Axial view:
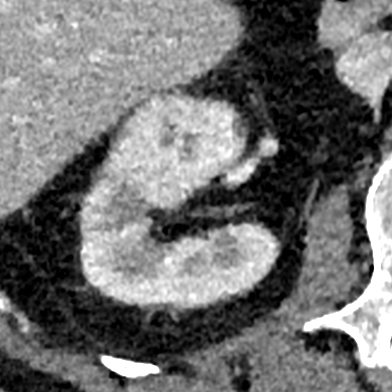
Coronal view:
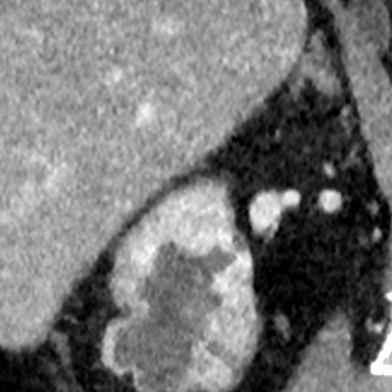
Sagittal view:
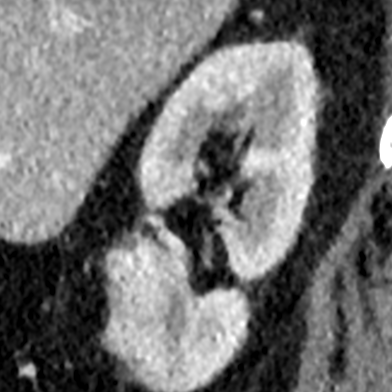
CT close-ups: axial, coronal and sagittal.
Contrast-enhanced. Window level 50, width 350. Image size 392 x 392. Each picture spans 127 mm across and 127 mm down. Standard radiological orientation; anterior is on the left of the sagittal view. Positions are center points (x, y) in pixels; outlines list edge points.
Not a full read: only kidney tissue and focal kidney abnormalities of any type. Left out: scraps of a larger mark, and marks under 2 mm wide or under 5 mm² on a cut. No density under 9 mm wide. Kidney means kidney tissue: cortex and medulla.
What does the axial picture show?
Right kidney tissue: outline (165, 96) (186, 96) (200, 101) (201, 104) (205, 106) (225, 106) (232, 108) (237, 116) (235, 121) (235, 131) (242, 135) (242, 150) (237, 153) (237, 160) (230, 167) (230, 170) (215, 173) (208, 182) (203, 185) (194, 185) (190, 179) (189, 191) (176, 200) (174, 204) (168, 204) (164, 207) (149, 207) (146, 210) (148, 236) (159, 243) (162, 248) (167, 248) (170, 243) (177, 243) (183, 238) (206, 238) (211, 231) (221, 231) (231, 226) (258, 226) (266, 229) (276, 240) (276, 258) (271, 262) (266, 274) (260, 277) (257, 282) (251, 286) (239, 289) (237, 293) (232, 296) (214, 298) (210, 303) (201, 306) (190, 306) (188, 308) (178, 308) (176, 306) (140, 306) (136, 303) (127, 303) (126, 300) (122, 298) (105, 296) (100, 289) (88, 281) (88, 275) (83, 271) (83, 262) (80, 257) (80, 246) (83, 241) (83, 233) (80, 228) (80, 212) (83, 207) (83, 198) (87, 196) (93, 183) (97, 181) (105, 157) (109, 155) (117, 135) (120, 134) (126, 126) (126, 121) (129, 120) (139, 108) (144, 108) (149, 101), at the level of its interpolar region.
- Right renal abnormality, at center (167, 140); only its edge is cut here.
- Abnormality of the right kidney, anteromedial part, 0.6 x 0.4 cm, at center (241, 126).
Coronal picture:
Right kidney tissue: outline (205, 184) (218, 186) (224, 190) (232, 218) (235, 244) (239, 248) (246, 250) (253, 262) (255, 269) (253, 292) (257, 306) (252, 316) (252, 322) (254, 327) (259, 331) (259, 336) (256, 344) (245, 357) (244, 364) (234, 383) (219, 389) (196, 389) (187, 391) (179, 381) (189, 375) (204, 372) (206, 369) (206, 367) (194, 358) (192, 352) (200, 332) (206, 324) (207, 314) (219, 305) (219, 297) (209, 291) (209, 286) (213, 280) (211, 275) (223, 268) (230, 261) (229, 257) (216, 249) (212, 250) (206, 255) (198, 256) (175, 246) (168, 244) (164, 245) (161, 248) (152, 273) (146, 279) (145, 288) (141, 293) (141, 297) (148, 304) (147, 311) (131, 326) (122, 328) (116, 336) (115, 357) (120, 364) (119, 367) (111, 367) (109, 365) (105, 355) (104, 339) (107, 327) (113, 322) (117, 314) (114, 263) (117, 253) (125, 240) (161, 203) (180, 192).
Right renal abnormality, outline (165, 244) (179, 247) (200, 256) (217, 249) (229, 256) (230, 262) (212, 275) (213, 281) (209, 289) (213, 294) (220, 297) (219, 306) (207, 315) (206, 325) (192, 353) (192, 354) (206, 366) (206, 371) (190, 375) (179, 381) (184, 389) (182, 391) (144, 391) (141, 377) (137, 373) (122, 370) (115, 358) (114, 349) (116, 346) (116, 335) (119, 329) (131, 325) (148, 307) (148, 305) (141, 298) (141, 292) (145, 287) (146, 277) (152, 272) (160, 249); cut off by the picture's edge.
0.6 x 0.4 cm abnormality of the right kidney, medial part, at center (241, 241).
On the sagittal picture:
Right kidney tissue: outline (276, 36) (297, 37) (303, 43) (309, 56) (312, 73) (315, 78) (317, 90) (315, 105) (315, 140) (313, 145) (311, 184) (306, 208) (296, 234) (289, 244) (286, 253) (271, 274) (249, 298) (246, 328) (232, 358) (209, 382) (191, 391) (162, 391) (134, 378) (110, 337) (109, 330) (114, 318) (110, 265) (111, 253) (116, 248) (129, 249) (133, 247) (137, 241) (147, 241) (151, 245) (152, 253) (155, 256) (188, 267) (192, 270) (197, 292) (201, 297) (206, 297) (218, 289) (227, 278) (231, 269) (226, 241) (221, 234) (221, 227) (229, 215) (239, 211) (242, 200) (249, 187) (249, 182) (242, 174) (242, 165) (251, 149) (253, 134) (249, 128) (241, 124) (236, 115) (231, 114) (221, 117) (200, 145) (194, 172) (162, 186) (157, 191) (147, 191) (140, 183) (140, 164) (144, 145) (149, 139) (152, 128) (164, 106) (185, 79) (210, 55) (217, 53) (230, 44) (249, 41) (253, 37).
- The right kidney has an abnormality of 0.6 x 0.5 cm, anterior interpolar region, at center (127, 242).
- Abnormality of the right kidney, at center (172, 322); only its edge is cut here.
The abnormality at center (241, 126) (axial), center (241, 241) (coronal) and center (127, 242) (sagittal) is one and the same: right kidney, anteromedial interpolar region, transverse 5 mm, AP 5 mm, craniocaudal 5 mm.